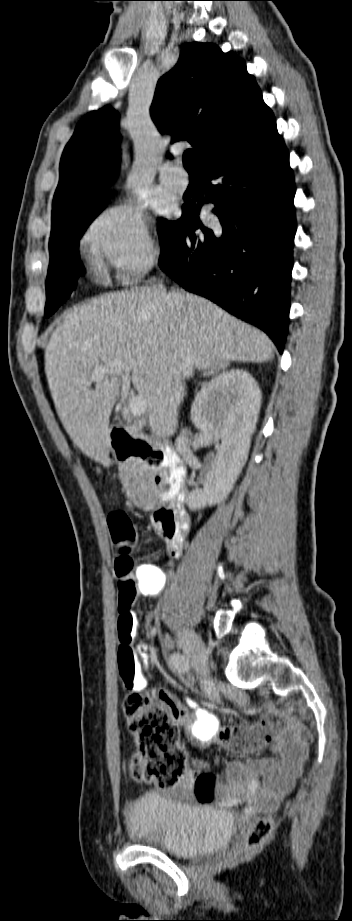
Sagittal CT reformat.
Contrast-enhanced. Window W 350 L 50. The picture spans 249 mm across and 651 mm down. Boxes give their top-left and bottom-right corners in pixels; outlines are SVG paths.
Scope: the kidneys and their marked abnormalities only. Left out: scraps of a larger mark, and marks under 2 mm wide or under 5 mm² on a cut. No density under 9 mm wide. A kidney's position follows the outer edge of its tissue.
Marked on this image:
Right kidney tissue: outline M231 369H244L248 371L250 376L259 387L260 401L256 426L251 438V452L239 475L236 478L233 487L226 495L223 501L221 503H216L214 505H207L201 511H192L188 507V499L194 490H200L202 488L204 485L203 482L206 478L205 475L209 472L213 463L216 461V448L217 446L222 444L218 441H206L201 438L200 430L195 426V423L191 417L192 405L196 395L203 386H205L222 373L229 371Z.
The right kidney shows no marked abnormality here.